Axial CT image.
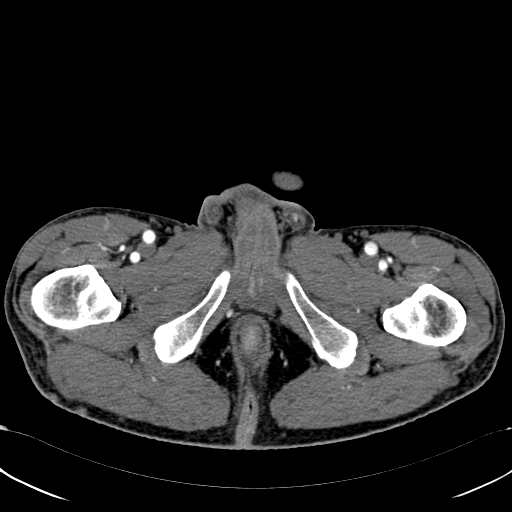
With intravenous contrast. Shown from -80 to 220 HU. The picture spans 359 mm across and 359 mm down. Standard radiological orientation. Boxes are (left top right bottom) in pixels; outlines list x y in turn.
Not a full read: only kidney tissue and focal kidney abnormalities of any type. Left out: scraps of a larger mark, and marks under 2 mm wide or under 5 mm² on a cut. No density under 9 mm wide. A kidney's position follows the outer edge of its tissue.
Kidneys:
No kidney is on this slice, which lies roughly 21 cm below the level of the kidney.